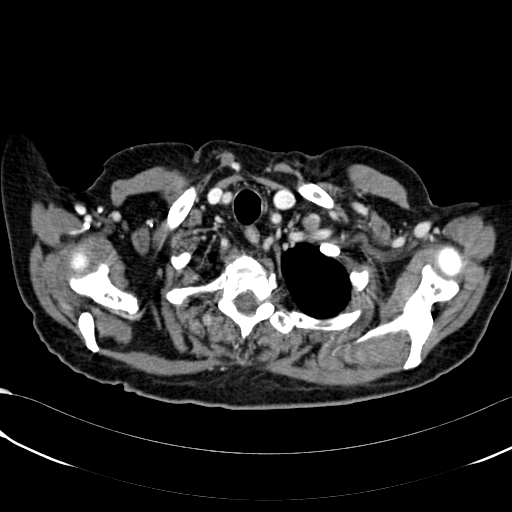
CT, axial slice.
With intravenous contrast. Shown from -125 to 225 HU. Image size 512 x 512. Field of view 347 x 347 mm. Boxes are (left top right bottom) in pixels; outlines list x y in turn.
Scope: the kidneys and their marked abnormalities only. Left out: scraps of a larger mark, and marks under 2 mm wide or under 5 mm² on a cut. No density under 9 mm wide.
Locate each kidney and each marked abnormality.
The slice lies above the level of the kidneys, by roughly 21 cm; no kidney tissue is cut.